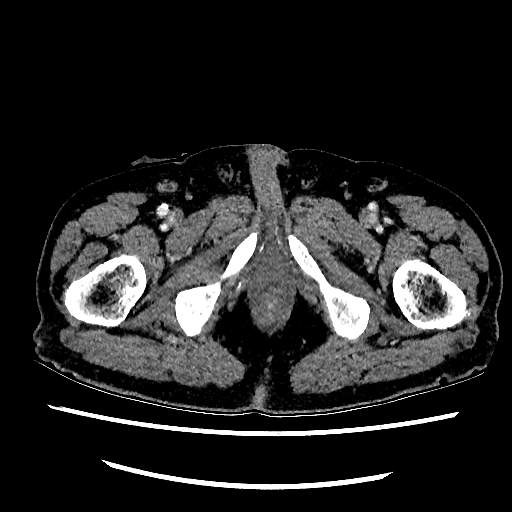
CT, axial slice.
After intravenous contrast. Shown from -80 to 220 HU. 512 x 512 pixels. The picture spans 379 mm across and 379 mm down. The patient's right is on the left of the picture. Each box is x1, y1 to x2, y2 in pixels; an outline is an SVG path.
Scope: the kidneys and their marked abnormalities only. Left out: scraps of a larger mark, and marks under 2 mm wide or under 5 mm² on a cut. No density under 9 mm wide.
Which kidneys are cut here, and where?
No kidney is on this slice, which lies roughly 23 cm below the level of the kidneys.
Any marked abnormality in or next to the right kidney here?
No.
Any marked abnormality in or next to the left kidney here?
No.